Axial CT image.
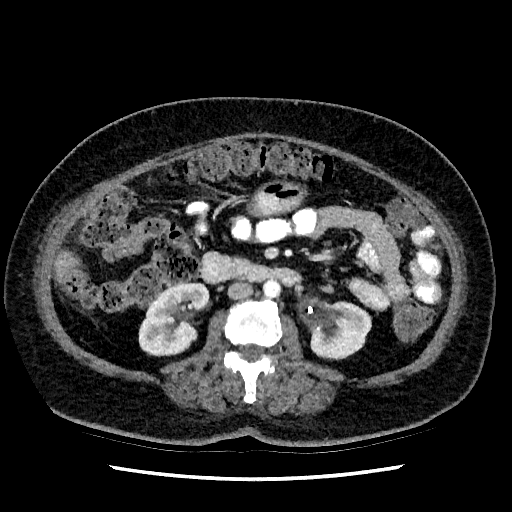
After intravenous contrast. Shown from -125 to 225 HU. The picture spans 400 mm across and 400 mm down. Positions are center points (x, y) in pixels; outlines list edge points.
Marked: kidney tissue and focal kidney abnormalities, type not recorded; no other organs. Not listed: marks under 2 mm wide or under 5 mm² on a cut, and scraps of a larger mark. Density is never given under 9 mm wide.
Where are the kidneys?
Right kidney tissue: outline (180, 283) (196, 283) (205, 285) (207, 291) (209, 292) (209, 301) (207, 302) (207, 305) (201, 310) (193, 310) (192, 308) (189, 308) (189, 304) (187, 302) (183, 302) (179, 304) (172, 315) (174, 319) (174, 327) (176, 328) (180, 324) (187, 323) (195, 329) (196, 339) (193, 341) (191, 346) (179, 353) (178, 355) (150, 355) (142, 348) (139, 340) (139, 330) (141, 328) (143, 320) (146, 318) (148, 307) (166, 289) (171, 288) (174, 285). Left kidney tissue: outline (337, 302) (352, 303) (353, 305) (365, 310) (370, 316) (372, 326) (370, 332) (366, 336) (364, 346) (357, 352) (343, 358) (321, 357) (316, 355) (312, 351) (310, 328) (313, 328) (314, 326) (320, 326) (321, 329) (327, 335) (331, 335) (337, 328) (337, 326) (335, 324) (339, 318) (338, 313) (334, 311) (334, 303).
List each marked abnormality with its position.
No focal abnormality is marked in either kidney on this image.